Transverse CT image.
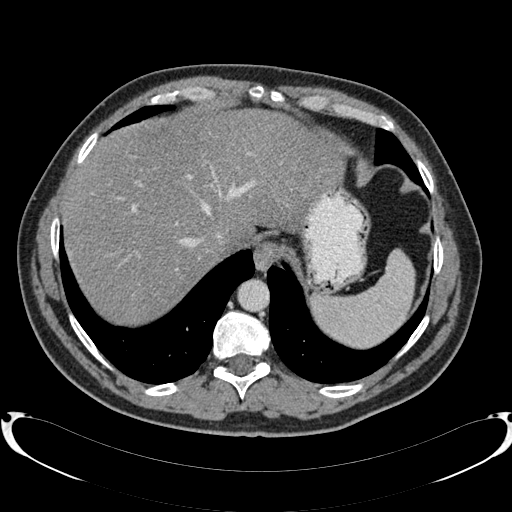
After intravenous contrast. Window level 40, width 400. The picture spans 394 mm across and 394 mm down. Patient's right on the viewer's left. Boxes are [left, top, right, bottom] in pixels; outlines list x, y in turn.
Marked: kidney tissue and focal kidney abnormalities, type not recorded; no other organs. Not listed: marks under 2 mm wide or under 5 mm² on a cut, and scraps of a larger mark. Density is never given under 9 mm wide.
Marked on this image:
No kidney is on this slice, which lies about 5 cm above the level of the kidneys.